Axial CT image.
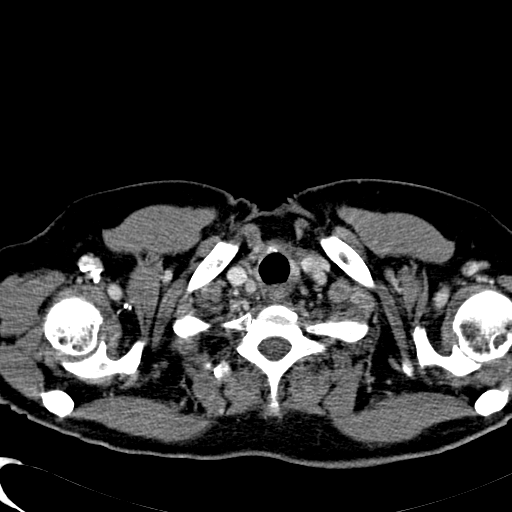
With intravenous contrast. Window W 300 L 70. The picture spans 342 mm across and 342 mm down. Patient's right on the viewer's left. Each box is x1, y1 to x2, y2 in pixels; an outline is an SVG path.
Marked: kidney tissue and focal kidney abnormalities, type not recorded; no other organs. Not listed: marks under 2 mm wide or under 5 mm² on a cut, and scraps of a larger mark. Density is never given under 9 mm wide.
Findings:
The slice lies above the level of the kidneys, by roughly 27 cm; no kidney tissue is cut.